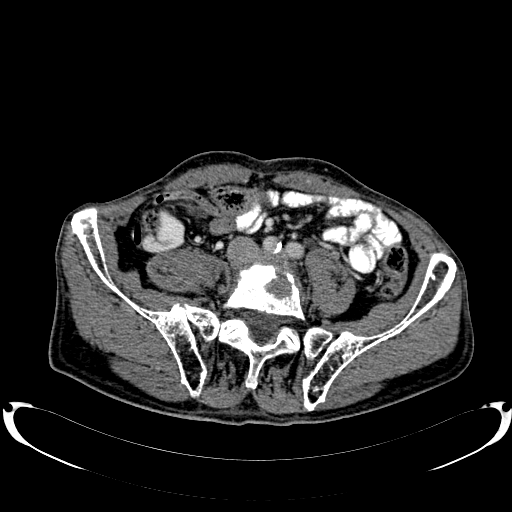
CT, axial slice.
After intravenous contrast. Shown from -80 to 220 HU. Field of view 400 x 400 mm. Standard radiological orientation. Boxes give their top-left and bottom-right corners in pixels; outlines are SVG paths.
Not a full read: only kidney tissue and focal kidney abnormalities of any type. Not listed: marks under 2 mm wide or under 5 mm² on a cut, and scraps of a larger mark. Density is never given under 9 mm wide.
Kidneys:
No kidney is on this slice, which lies about 4 cm below the level of the kidneys.